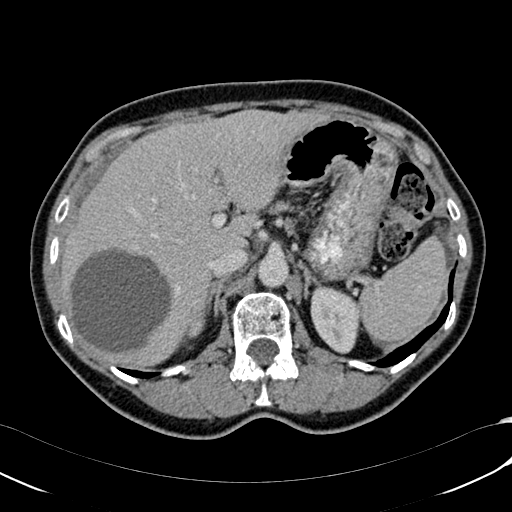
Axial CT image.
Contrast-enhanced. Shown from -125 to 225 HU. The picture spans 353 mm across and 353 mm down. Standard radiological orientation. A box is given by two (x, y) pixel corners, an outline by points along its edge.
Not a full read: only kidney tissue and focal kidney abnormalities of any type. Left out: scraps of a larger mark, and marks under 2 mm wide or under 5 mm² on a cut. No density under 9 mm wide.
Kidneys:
Right kidney (189, 316)-(206, 337). Left kidney (310, 287)-(359, 356), cut through its upper pole.
No focal abnormality is marked in either kidney on this image.